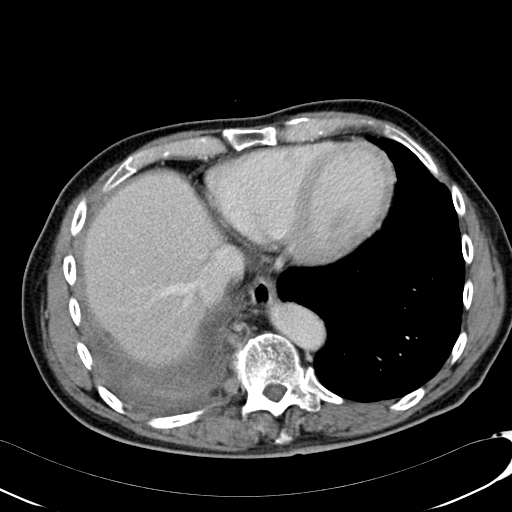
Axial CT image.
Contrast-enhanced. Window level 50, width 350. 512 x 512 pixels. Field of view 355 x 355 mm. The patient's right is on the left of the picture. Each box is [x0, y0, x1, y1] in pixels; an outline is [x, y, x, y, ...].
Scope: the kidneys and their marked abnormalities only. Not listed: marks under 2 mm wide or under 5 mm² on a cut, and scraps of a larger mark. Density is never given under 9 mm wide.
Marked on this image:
No kidney is on this slice, which lies roughly 5 cm above the level of the kidneys.